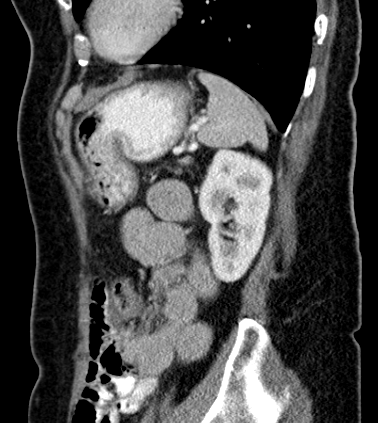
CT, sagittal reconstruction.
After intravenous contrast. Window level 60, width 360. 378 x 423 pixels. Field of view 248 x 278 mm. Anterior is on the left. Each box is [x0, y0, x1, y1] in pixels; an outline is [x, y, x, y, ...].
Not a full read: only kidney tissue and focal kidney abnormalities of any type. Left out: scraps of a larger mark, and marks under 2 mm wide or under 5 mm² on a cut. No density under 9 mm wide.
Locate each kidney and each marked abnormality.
Left kidney tissue: [197, 147, 274, 285].
The left kidney shows no marked abnormality here.